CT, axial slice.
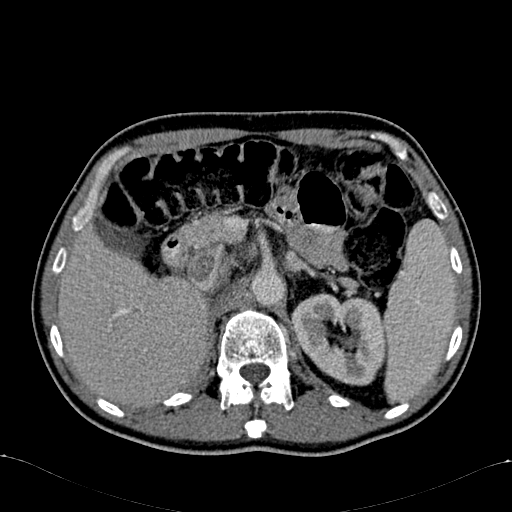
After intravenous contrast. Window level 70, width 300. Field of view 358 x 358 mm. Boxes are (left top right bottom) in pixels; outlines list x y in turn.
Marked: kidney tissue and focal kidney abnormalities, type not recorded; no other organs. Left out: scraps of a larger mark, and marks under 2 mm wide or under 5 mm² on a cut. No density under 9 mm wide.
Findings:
There is no right kidney. The left renal parenchyma is at (290 291 387 388), cut through its upper third.
No focal abnormality is marked in the left kidney on this image.